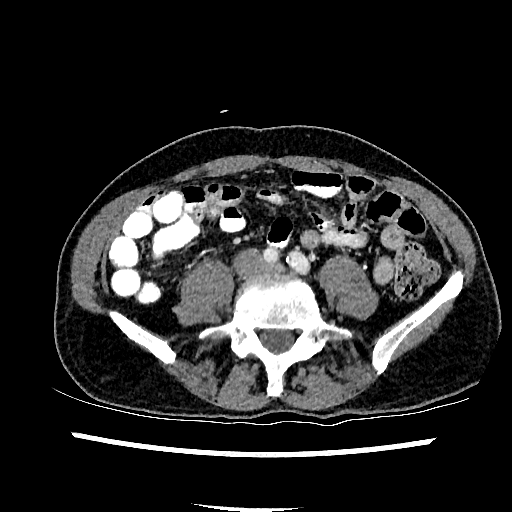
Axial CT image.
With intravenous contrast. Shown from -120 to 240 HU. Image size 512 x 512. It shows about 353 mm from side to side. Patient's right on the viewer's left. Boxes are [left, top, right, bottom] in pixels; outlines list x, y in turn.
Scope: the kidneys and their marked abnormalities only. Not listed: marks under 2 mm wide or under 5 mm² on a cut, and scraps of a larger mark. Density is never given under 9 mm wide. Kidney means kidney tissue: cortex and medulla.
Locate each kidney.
The slice lies below the level of the kidneys, by about 5 cm; no kidney tissue is cut.
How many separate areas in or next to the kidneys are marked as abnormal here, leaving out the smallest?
None.